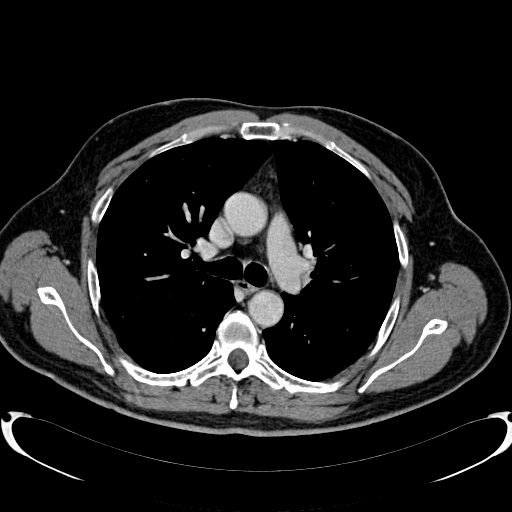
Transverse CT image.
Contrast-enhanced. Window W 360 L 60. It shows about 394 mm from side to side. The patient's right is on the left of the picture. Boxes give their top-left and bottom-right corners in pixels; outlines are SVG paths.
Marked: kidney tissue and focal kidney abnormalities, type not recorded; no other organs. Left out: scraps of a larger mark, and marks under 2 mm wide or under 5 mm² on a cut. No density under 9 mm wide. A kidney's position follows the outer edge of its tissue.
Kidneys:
The slice lies above the level of the kidneys, by about 16 cm; no kidney tissue is cut.